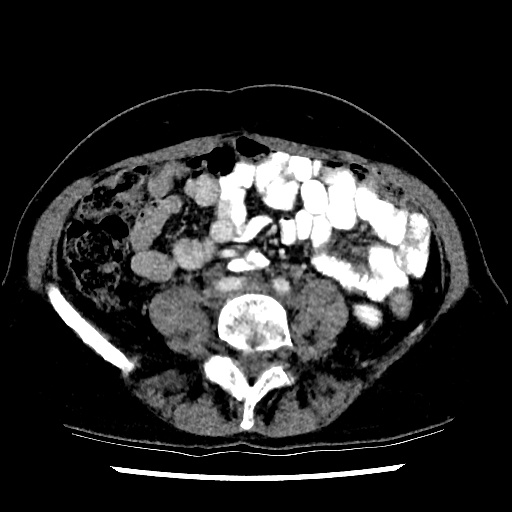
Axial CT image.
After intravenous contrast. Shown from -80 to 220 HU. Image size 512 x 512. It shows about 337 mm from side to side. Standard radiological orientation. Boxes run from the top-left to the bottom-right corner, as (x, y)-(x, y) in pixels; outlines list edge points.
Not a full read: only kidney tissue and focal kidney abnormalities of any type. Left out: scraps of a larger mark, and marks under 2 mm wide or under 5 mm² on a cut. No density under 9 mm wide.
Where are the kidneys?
This slice is roughly 3 cm below the level of the kidneys and shows no kidney.
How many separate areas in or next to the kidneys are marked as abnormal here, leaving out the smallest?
None.